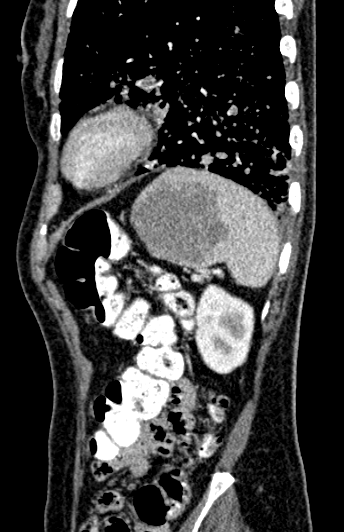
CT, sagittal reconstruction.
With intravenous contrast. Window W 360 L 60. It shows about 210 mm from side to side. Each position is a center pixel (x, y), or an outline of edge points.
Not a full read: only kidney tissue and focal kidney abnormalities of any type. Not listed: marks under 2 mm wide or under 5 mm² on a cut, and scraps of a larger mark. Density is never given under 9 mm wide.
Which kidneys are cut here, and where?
Left kidney tissue: outline (210, 286) (217, 286) (223, 289) (230, 297) (241, 300) (250, 306) (253, 311) (253, 331) (251, 334) (250, 346) (246, 353) (245, 359) (240, 365) (227, 373) (220, 373) (206, 362) (201, 354) (201, 349) (196, 340) (196, 333) (199, 329) (199, 326) (196, 321) (197, 306) (201, 301) (204, 291).
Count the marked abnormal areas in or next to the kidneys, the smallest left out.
None.
No focal lesion is recorded in the left kidney on this cut.